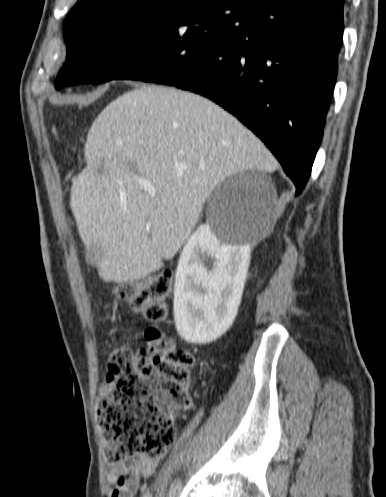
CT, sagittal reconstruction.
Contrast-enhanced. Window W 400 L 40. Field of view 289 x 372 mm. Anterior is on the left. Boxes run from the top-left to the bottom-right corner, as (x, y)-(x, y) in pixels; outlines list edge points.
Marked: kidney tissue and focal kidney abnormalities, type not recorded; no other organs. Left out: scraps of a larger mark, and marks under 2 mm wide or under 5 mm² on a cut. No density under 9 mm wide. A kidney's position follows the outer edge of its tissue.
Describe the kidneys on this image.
Right kidney tissue: outline (204, 222) (211, 226) (213, 231) (218, 236) (219, 240) (223, 240) (231, 244) (256, 243) (256, 246) (252, 249) (251, 254) (249, 256) (248, 277) (245, 280) (243, 294) (241, 296) (240, 303) (237, 308) (237, 315) (233, 320) (232, 326) (215, 341) (211, 343) (201, 344) (188, 343) (182, 339) (177, 332) (175, 325) (175, 316) (173, 314) (173, 291) (175, 289) (175, 271) (177, 263) (180, 258) (181, 251) (184, 248) (184, 245) (189, 237) (196, 230) (197, 227) (201, 225) (199, 223).
Abnormality of the right kidney, posterior upper pole, 6.2 x 5.3 cm, outline (248, 169) (264, 170) (269, 173) (267, 176) (271, 179) (273, 184) (274, 193) (276, 195) (278, 205) (275, 223) (268, 235) (261, 241) (253, 245) (231, 245) (229, 243) (219, 241) (210, 226) (207, 224) (207, 206) (205, 201) (214, 187) (217, 186) (226, 177); attenuation near 35 HU, lower than the kidney tissue beside it (about 145 HU).